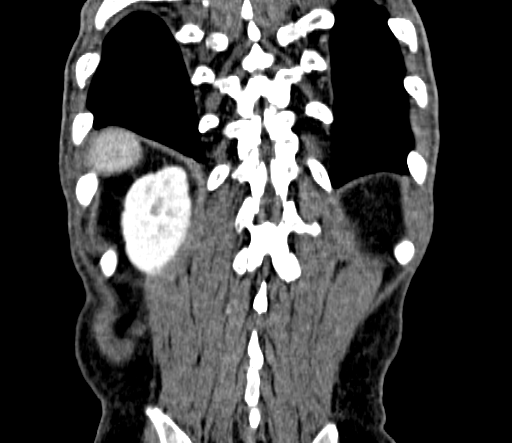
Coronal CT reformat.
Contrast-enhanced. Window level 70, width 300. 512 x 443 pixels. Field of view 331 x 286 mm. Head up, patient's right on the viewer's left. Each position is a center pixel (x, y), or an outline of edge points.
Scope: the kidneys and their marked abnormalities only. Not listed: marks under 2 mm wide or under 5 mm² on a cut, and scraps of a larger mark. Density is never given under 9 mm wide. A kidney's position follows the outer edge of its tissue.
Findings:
Right kidney tissue: outline (170, 167) (180, 167) (183, 175) (189, 184) (189, 212) (191, 214) (191, 220) (188, 222) (187, 226) (183, 231) (183, 234) (177, 241) (177, 251) (168, 258) (166, 262) (159, 265) (155, 271) (143, 271) (141, 269) (138, 269) (132, 262) (133, 258) (128, 252) (127, 236) (123, 232) (125, 228) (123, 220) (124, 204) (128, 198) (129, 191) (132, 189) (138, 179) (149, 174) (157, 174) (162, 170) (168, 169). No left kidney on this image.
The right kidney shows no marked abnormality here.